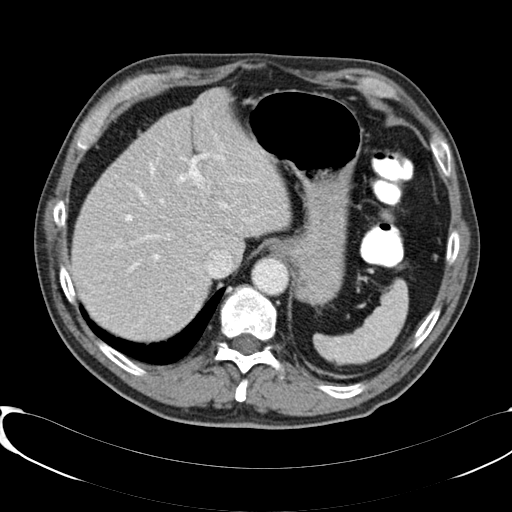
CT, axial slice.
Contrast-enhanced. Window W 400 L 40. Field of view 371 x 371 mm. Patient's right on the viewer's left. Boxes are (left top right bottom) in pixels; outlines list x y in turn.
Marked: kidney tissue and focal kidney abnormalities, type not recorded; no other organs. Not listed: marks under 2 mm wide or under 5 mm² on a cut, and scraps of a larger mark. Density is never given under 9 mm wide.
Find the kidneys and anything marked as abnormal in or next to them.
No kidney is on this slice, which lies roughly 4 cm above the level of the kidneys.